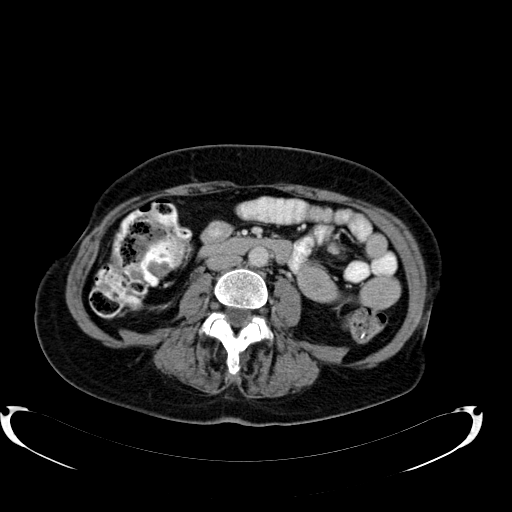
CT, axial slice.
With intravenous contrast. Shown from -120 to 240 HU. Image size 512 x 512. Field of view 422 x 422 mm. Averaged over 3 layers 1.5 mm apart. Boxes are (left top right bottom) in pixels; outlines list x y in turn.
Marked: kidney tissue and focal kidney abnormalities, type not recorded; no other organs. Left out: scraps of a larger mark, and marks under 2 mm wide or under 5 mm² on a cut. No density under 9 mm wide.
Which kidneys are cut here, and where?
The slice lies below the level of the kidneys, by less than 3 cm; no kidney tissue is cut.
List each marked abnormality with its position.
None.